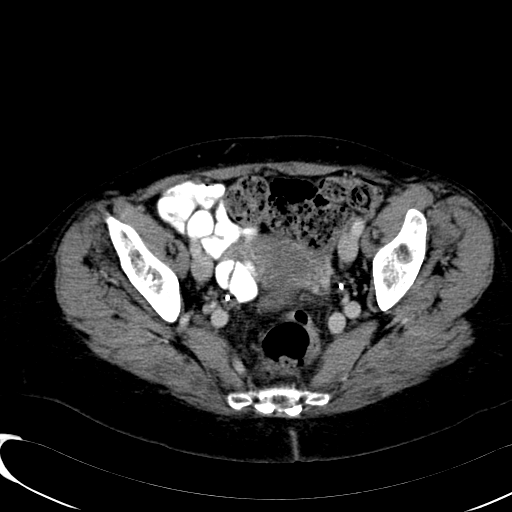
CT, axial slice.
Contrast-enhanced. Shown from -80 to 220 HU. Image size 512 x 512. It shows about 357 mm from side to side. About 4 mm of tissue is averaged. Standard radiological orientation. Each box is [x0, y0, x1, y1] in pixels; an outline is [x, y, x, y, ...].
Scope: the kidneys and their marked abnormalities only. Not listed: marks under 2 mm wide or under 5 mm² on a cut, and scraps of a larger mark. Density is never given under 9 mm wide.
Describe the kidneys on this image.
The slice lies below the level of the kidneys, by about 12 cm; no kidney tissue is cut.